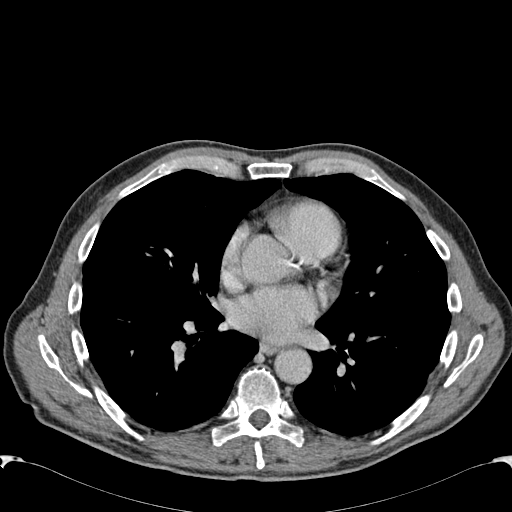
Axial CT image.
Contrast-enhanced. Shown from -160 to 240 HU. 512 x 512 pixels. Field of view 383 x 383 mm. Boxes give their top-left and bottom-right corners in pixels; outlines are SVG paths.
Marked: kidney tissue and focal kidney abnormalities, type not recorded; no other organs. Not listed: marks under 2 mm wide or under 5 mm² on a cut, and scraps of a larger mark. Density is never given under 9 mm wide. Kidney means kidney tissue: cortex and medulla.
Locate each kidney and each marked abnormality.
No kidney is on this slice, which lies roughly 11 cm above the level of the kidneys.